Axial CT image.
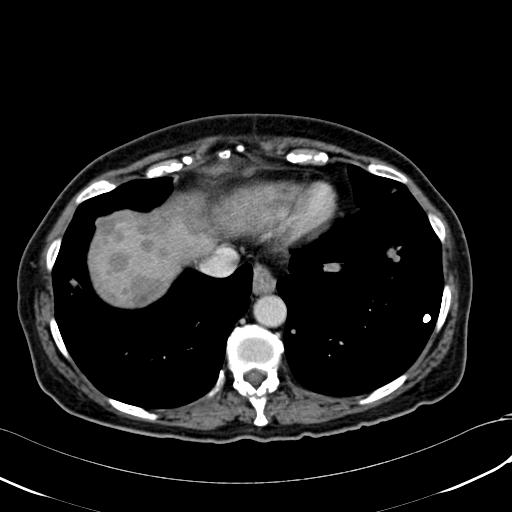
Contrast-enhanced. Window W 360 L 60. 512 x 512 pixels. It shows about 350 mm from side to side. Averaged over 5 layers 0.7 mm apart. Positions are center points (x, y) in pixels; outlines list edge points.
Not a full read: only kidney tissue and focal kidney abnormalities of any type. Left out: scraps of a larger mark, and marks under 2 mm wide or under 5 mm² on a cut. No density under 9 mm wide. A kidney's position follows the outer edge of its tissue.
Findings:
The slice lies above the level of the kidneys, by about 6 cm; no kidney tissue is cut.